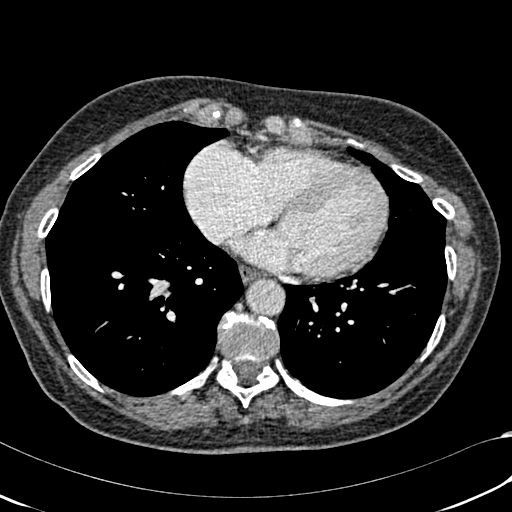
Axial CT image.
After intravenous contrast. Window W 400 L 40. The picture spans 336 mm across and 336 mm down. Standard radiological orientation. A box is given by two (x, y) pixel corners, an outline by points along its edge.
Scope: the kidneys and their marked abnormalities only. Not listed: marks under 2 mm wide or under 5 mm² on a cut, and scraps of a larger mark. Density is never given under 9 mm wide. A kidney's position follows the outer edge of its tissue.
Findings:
The slice lies above the level of the kidneys, by about 8 cm; no kidney tissue is cut.